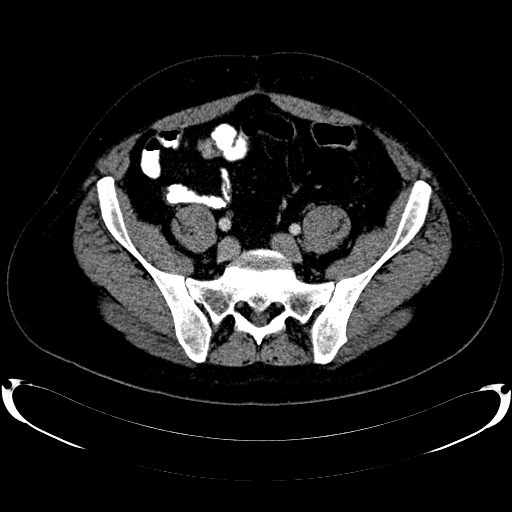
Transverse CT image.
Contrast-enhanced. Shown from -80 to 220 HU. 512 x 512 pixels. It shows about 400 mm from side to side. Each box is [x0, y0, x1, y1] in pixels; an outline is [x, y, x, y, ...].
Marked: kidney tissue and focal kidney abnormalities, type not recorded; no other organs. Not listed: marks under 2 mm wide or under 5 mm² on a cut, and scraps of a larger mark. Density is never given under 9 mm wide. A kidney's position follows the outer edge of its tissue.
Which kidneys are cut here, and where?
This slice is roughly 9 cm below the level of the kidneys and shows no kidney.
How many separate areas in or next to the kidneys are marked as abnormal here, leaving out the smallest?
None.